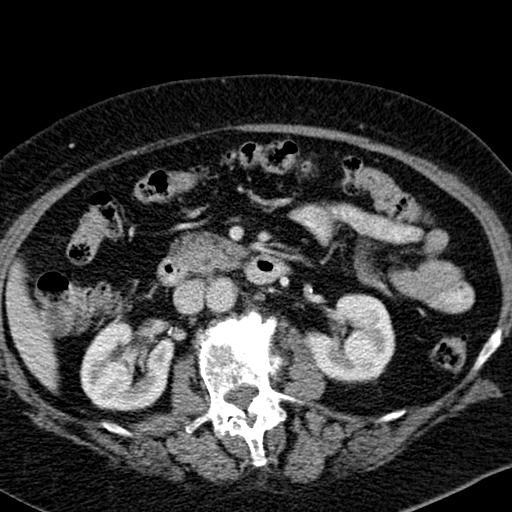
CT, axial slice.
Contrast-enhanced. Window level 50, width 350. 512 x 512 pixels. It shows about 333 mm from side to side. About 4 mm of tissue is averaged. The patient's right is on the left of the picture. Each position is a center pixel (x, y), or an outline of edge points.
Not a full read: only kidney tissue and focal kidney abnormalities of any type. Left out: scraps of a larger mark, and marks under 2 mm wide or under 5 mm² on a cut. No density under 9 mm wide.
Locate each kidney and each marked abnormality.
Right kidney tissue: outline (114, 321) (123, 321) (124, 323) (129, 324) (129, 326) (131, 327) (131, 338) (129, 339) (129, 343) (125, 346) (119, 347) (117, 352) (114, 353) (114, 354) (116, 360) (120, 360) (123, 355) (129, 353) (134, 355) (134, 364) (132, 365) (131, 372) (129, 373) (132, 375) (133, 386) (134, 386) (141, 378) (145, 376) (146, 364) (148, 363) (149, 357) (151, 356) (152, 351) (161, 341) (169, 340) (174, 346) (171, 364) (169, 365) (168, 377) (166, 378) (165, 389) (155, 399) (154, 403) (144, 408) (132, 410) (116, 410) (98, 407) (89, 398) (85, 390) (83, 389) (83, 384) (81, 383) (81, 366) (83, 365) (83, 360) (85, 359) (86, 351) (88, 350) (88, 347) (91, 345) (95, 337), at the level of its interpolar region. Left kidney tissue: outline (344, 295) (369, 295) (370, 297) (377, 298) (383, 303) (387, 313) (389, 314) (389, 317) (391, 318) (392, 328) (394, 329) (395, 335) (394, 355) (384, 368) (383, 372) (377, 378) (373, 378) (372, 380) (344, 381) (329, 377) (321, 371) (320, 367) (317, 364) (317, 361) (314, 358) (314, 355) (312, 354) (311, 347) (306, 341) (306, 335) (315, 332) (316, 334) (327, 335) (328, 337) (335, 338) (336, 340) (338, 340) (342, 347) (344, 345) (347, 338) (350, 337) (352, 332) (355, 330) (355, 328) (352, 326) (351, 322) (341, 320) (340, 315) (337, 311) (338, 300), cut through its interpolar region.
No focal abnormality is recorded in either kidney on this cut.